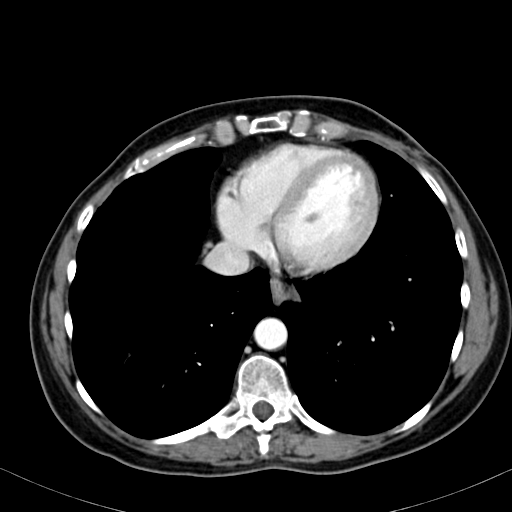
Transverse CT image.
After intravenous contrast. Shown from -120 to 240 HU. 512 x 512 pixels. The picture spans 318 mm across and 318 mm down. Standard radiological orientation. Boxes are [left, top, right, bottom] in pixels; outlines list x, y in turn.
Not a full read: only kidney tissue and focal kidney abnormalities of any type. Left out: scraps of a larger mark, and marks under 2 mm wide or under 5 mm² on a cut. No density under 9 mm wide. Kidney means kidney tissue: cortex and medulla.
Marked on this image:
No kidney is on this slice, which lies roughly 7 cm above the level of the kidneys.